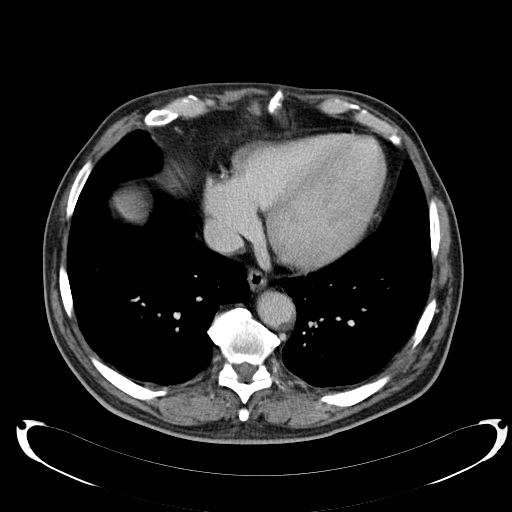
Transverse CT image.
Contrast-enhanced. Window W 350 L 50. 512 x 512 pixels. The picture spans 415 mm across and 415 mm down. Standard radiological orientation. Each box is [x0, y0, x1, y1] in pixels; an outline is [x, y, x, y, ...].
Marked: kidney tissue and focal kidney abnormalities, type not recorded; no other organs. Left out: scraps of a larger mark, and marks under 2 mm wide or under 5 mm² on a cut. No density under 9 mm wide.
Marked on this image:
The slice lies above the level of the kidneys, by roughly 10 cm; no kidney tissue is cut.